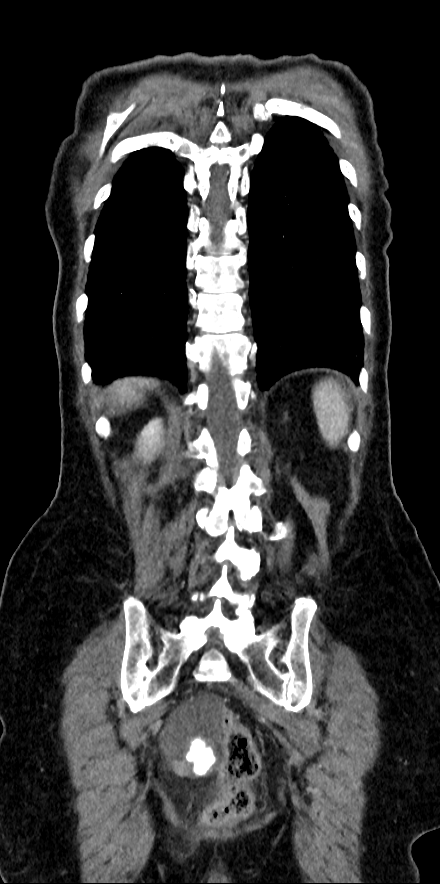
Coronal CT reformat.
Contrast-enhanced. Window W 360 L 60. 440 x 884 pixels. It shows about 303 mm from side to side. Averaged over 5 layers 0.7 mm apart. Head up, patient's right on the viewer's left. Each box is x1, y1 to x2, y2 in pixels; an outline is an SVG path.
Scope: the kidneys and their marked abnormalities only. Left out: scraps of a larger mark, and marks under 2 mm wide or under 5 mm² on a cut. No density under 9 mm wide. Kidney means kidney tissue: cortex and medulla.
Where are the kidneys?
Right kidney tissue: outline M153 421H158L161 423V428L156 444V448H154L148 453H145L140 448L139 439L143 434V429L149 423Z. No left kidney on this image.
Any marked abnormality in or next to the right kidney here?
No. No focal abnormality is marked in the right kidney on this image.
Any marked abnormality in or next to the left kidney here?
No.